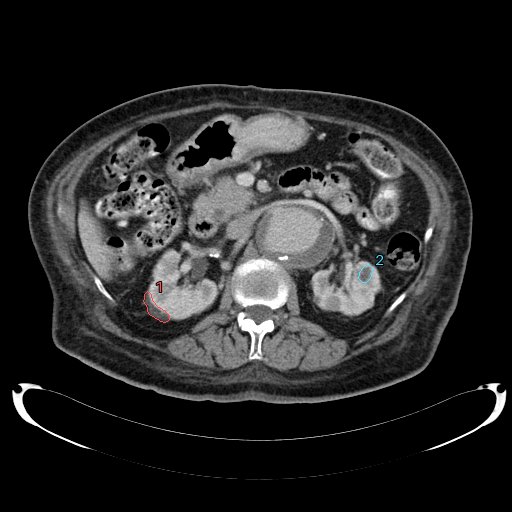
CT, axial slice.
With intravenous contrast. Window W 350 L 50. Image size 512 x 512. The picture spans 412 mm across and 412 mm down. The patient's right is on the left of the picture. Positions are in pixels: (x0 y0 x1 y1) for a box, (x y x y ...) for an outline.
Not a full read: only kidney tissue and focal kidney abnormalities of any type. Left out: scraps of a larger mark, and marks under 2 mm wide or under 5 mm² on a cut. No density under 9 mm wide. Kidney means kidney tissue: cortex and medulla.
Right kidney tissue: outline (169 249 173 249 179 256 178 269 180 275 176 283 178 286 194 287 207 279 214 282 219 287 218 294 215 299 203 312 189 317 181 318 179 320 176 318 170 318 164 312 158 309 151 301 149 294 150 285 153 279 153 272 157 262). Left kidney tissue: outline (359 261 367 261 372 263 379 272 380 291 375 296 374 306 368 311 358 314 357 316 348 316 347 314 337 311 326 311 325 309 319 307 318 303 321 300 317 297 314 297 313 295 312 277 314 273 318 271 328 271 331 273 331 276 329 277 329 281 338 288 343 288 345 292 347 292 350 290 352 273 355 263).
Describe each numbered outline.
1. The right kidney has a focal abnormality of 27 mm, posterolateral part, about 5 HU inside, darker than the nearby kidney tissue (about 120 HU).
2. The left kidney has a focal abnormality of 12 mm, anterolateral part.
Marked but not outlined on the picture:
Focal abnormality of the left kidney, medial part, 5 mm, at (314 296 322 304).